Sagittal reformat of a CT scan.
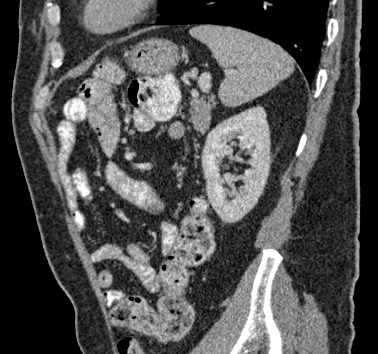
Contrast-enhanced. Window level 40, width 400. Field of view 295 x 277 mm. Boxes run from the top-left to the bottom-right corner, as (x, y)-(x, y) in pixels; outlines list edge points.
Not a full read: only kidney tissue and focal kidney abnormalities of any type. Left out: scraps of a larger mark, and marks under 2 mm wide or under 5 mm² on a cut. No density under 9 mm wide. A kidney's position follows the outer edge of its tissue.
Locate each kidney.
Left kidney tissue: outline (253, 108) (262, 108) (264, 110) (266, 113) (266, 120) (271, 133) (269, 176) (264, 190) (258, 199) (256, 205) (239, 221) (233, 224) (226, 224) (217, 215) (207, 194) (206, 176) (203, 168) (205, 142) (208, 135) (224, 120).
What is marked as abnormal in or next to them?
The left kidney shows no marked abnormality here.